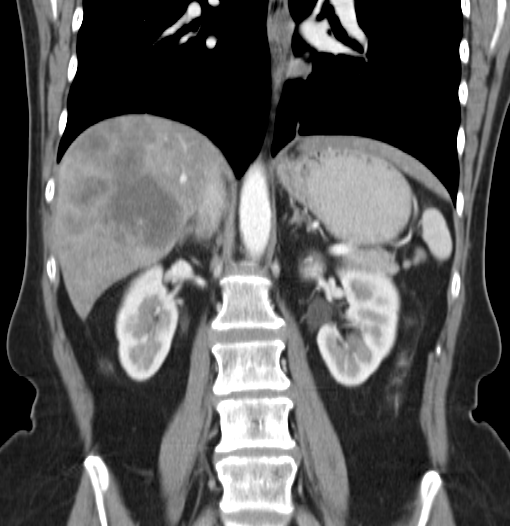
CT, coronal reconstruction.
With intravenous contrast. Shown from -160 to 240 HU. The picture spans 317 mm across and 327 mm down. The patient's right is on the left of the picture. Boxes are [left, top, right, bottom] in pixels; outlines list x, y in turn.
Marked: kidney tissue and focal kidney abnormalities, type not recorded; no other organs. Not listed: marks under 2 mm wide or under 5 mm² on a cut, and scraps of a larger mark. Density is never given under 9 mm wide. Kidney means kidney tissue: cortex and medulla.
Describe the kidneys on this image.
The right renal parenchyma is at [114, 263, 179, 383]. Left kidney tissue: in two parts, [301, 258, 325, 280] and outline [348, 267, 366, 272, 379, 273, 389, 278, 392, 281, 392, 283, 396, 286, 396, 290, 398, 293, 397, 298, 399, 300, 399, 319, 397, 334, 395, 337, 395, 343, 392, 350, 389, 355, 380, 363, 377, 369, 367, 381, 358, 386, 345, 386, 334, 379, 321, 354, 317, 342, 317, 337, 320, 330, 327, 325, 334, 325, 337, 328, 338, 337, 343, 342, 351, 341, 358, 334, 358, 330, 349, 325, 349, 320, 345, 315, 350, 305, 347, 300, 348, 296, 343, 291, 339, 277, 339, 271, 342, 268].
No lesion is recorded in either kidney on this cut.